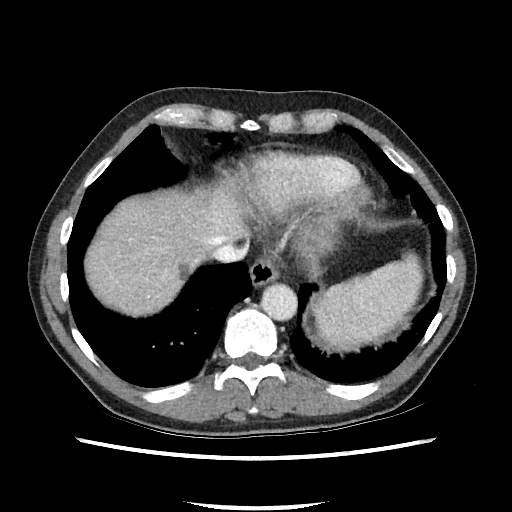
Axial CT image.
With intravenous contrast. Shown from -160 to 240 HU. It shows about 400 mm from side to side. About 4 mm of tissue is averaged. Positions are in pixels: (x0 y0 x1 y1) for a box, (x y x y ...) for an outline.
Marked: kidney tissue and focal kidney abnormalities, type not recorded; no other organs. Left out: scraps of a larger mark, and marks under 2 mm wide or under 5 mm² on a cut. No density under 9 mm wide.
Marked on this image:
The slice lies above the level of the kidneys, by about 6 cm; no kidney tissue is cut.